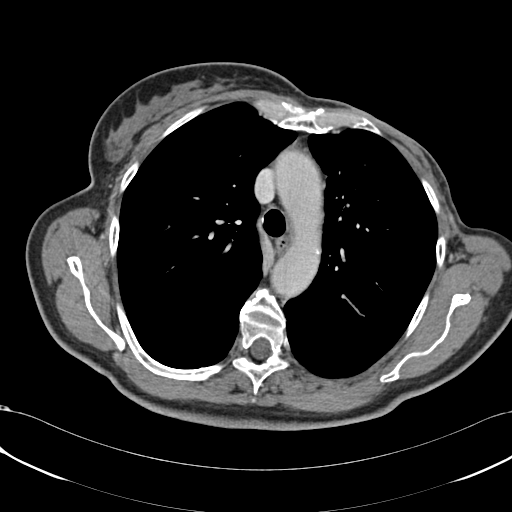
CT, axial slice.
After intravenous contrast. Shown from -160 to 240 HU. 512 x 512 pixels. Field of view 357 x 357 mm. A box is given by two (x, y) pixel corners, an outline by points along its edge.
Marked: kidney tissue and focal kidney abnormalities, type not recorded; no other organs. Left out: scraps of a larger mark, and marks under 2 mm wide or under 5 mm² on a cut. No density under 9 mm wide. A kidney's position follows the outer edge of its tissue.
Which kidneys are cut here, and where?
No kidney is on this slice, which lies about 20 cm above the level of the kidneys.
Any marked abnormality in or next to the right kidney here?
No.
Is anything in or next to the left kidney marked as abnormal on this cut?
No.